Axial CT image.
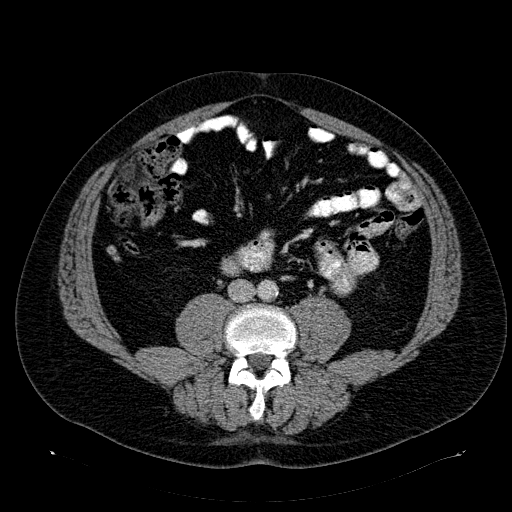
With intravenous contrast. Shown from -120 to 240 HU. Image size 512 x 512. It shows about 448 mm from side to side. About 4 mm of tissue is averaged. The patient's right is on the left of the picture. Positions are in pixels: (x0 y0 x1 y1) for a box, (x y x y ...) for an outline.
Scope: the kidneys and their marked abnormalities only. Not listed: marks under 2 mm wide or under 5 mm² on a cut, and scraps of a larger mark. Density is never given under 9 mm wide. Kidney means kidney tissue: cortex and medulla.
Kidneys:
No kidney is on this slice, which lies less than 3 cm below the level of the kidneys.